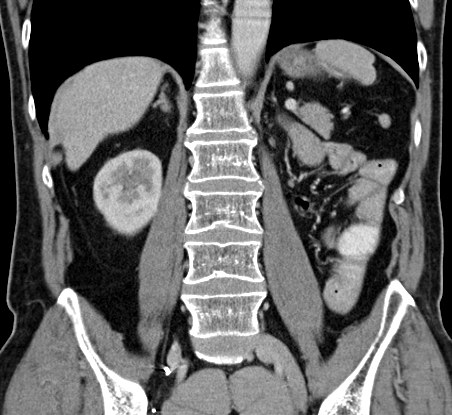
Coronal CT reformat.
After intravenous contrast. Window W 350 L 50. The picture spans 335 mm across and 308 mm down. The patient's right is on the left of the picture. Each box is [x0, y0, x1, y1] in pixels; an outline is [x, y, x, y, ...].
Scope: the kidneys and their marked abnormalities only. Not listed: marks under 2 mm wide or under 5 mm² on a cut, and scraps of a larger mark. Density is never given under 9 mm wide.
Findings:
Right kidney tissue: outline [136, 149, 146, 149, 154, 153, 159, 158, 162, 168, 162, 189, 159, 204, 152, 219, 140, 230, 131, 235, 126, 235, 118, 232, 111, 227, 107, 223, 104, 215, 98, 209, 94, 198, 94, 182, 99, 171, 107, 161, 123, 152]. No left kidney on this image.
No focal abnormality is marked in the right kidney on this image.